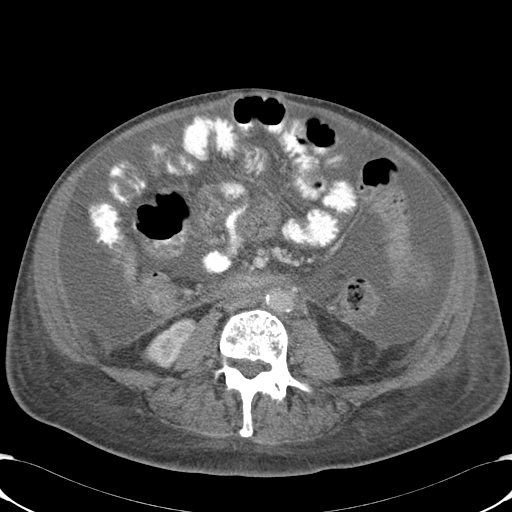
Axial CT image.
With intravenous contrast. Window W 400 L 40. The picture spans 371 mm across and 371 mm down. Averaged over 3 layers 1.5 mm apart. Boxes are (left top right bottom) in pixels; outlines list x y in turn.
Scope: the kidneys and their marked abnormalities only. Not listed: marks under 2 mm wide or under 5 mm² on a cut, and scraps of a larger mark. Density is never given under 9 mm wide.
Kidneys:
The right renal parenchyma is at (144 317 197 369), cut through its lower pole. This cut lies at the very end of the left kidney.
No focal abnormality is marked in the right kidney on this image.